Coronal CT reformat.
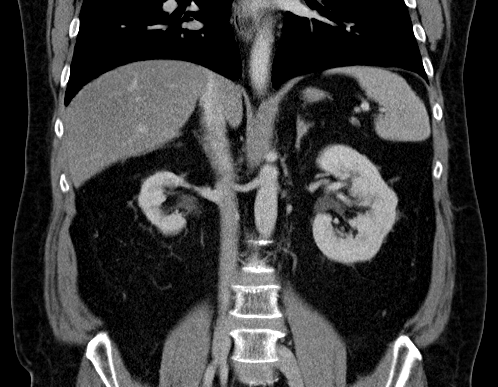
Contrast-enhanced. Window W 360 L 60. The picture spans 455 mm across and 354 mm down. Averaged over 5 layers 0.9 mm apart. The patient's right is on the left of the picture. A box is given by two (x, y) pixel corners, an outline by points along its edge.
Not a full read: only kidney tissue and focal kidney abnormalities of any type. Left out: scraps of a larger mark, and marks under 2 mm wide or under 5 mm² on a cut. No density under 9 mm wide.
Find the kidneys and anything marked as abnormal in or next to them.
Right kidney (136, 170)-(188, 236). Left kidney tissue: (311, 143)-(400, 265).
No focal abnormality is marked in either kidney on this image.